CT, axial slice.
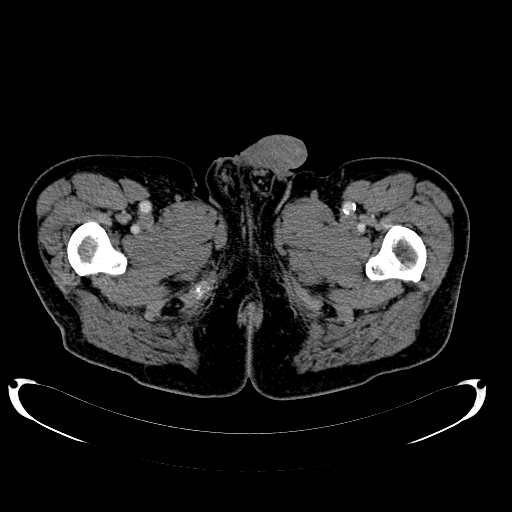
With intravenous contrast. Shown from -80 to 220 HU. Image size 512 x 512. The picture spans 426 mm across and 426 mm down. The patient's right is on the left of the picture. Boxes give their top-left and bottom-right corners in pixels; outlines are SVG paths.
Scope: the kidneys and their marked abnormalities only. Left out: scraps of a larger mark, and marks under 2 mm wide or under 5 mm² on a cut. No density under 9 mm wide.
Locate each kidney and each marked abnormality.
The slice lies below the level of the kidneys, by roughly 24 cm; no kidney tissue is cut.